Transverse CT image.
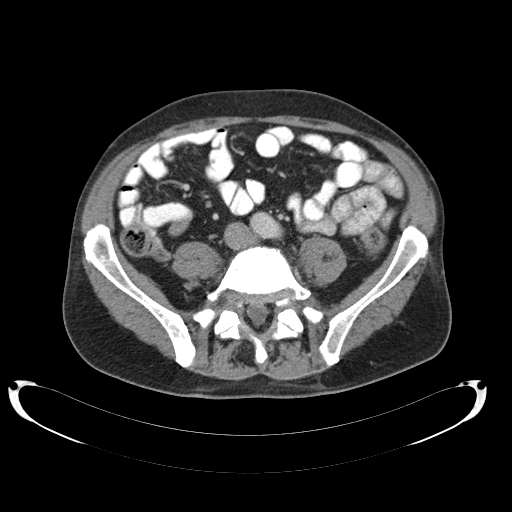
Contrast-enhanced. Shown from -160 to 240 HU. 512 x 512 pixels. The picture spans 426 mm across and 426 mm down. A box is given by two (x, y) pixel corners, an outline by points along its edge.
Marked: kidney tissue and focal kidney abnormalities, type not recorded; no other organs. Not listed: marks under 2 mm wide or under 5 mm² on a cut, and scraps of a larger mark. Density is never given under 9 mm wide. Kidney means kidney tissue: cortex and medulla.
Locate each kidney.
This slice is roughly 3 cm below the level of the kidneys and shows no kidney.
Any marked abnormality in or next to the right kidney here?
No.
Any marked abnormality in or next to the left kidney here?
No.